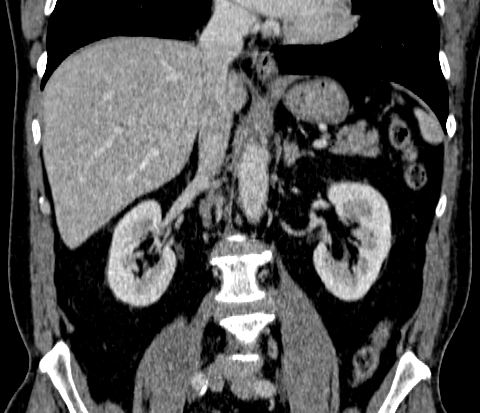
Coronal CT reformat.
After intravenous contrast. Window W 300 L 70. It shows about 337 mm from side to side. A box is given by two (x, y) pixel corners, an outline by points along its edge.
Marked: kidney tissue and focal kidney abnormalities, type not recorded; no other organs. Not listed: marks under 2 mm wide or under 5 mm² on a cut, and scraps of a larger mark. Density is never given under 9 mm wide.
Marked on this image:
Right kidney (106, 199)-(178, 310). Left kidney tissue: (311, 180)-(394, 304).
No abnormality is recorded in the left kidney on this cut.